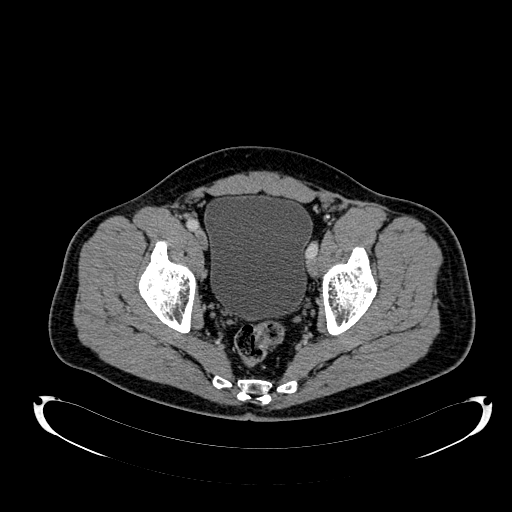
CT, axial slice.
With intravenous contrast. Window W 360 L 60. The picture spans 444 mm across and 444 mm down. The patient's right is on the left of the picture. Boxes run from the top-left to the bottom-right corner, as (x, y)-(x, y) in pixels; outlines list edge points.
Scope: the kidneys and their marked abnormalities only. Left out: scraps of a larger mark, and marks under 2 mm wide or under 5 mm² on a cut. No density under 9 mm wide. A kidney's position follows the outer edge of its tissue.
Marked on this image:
The slice lies below the level of the kidneys, by roughly 14 cm; no kidney tissue is cut.